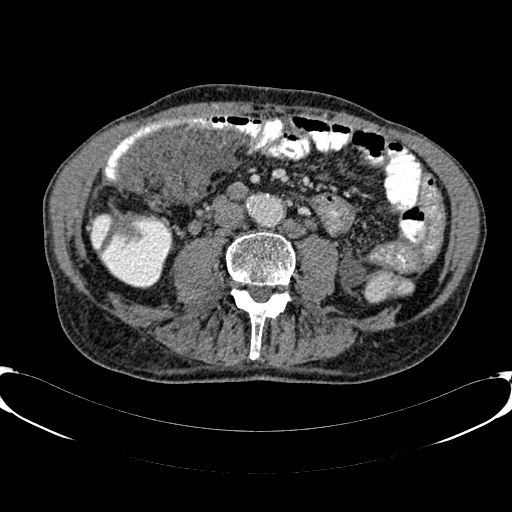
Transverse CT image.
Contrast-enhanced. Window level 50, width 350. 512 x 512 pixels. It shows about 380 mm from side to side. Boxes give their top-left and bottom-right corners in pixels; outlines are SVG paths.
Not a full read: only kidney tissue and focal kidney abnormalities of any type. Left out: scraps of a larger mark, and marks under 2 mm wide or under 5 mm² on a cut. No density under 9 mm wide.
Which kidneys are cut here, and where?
The slice lies below the level of the kidneys, by about 3 cm; no kidney tissue is cut.
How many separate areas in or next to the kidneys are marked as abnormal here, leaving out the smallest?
None.